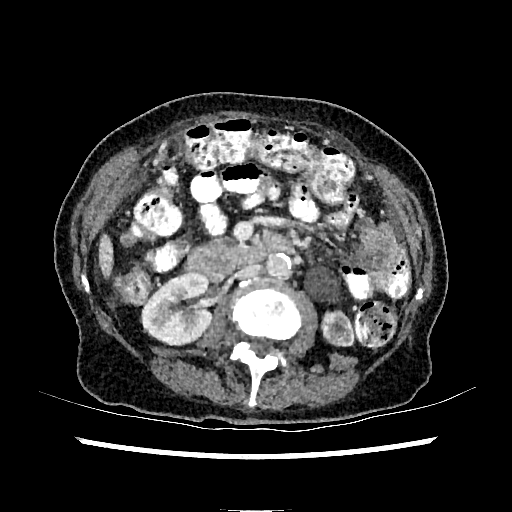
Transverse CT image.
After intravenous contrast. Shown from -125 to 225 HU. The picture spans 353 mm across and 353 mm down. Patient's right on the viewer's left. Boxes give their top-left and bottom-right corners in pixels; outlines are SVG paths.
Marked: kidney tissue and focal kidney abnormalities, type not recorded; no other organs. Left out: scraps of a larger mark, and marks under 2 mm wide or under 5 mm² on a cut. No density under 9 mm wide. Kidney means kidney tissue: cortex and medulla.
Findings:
Right kidney x1=139 y1=273 x2=213 y2=347. Left kidney tissue: x1=322 y1=310 x2=356 y2=349, at the level of its lower third.
No focal abnormality is marked in either kidney on this image.